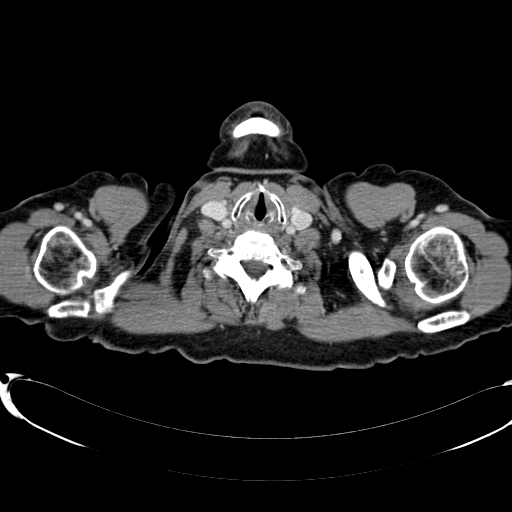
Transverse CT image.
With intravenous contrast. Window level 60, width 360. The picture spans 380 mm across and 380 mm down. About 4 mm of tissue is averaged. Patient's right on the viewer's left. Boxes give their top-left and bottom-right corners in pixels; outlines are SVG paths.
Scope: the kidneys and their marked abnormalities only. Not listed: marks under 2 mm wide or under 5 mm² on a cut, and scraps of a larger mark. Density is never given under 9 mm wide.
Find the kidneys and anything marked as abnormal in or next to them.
No kidney is on this slice, which lies about 31 cm above the level of the kidneys.